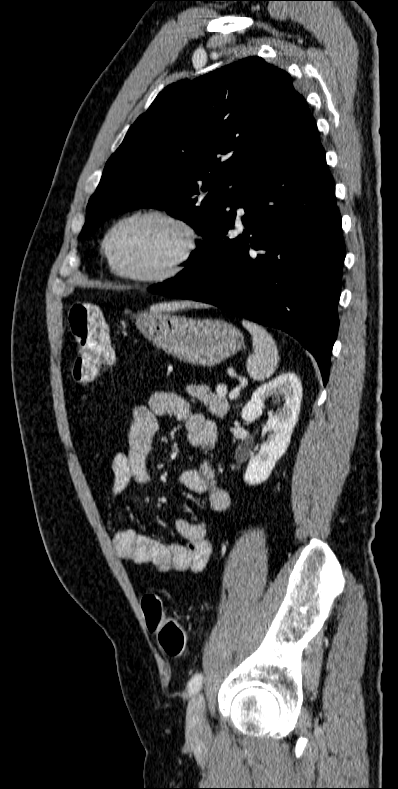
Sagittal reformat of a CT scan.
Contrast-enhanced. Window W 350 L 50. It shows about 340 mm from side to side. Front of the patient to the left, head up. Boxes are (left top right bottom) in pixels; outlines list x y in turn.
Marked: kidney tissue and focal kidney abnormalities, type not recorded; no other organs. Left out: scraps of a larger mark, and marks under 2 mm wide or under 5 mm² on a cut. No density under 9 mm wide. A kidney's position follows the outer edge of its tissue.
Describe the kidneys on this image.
Left kidney (240 370 304 486).
No focal abnormality is marked in the left kidney on this image.